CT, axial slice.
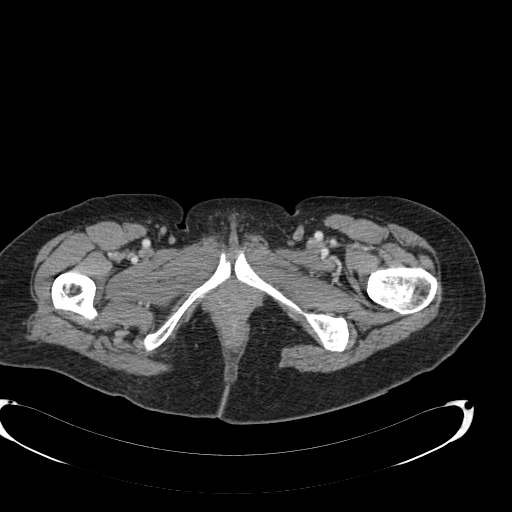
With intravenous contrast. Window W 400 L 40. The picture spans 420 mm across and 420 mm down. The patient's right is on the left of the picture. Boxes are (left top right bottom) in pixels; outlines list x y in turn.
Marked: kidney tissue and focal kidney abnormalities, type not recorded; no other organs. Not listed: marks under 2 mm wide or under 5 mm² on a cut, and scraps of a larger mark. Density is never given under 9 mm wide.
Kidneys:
No kidney is on this slice, which lies about 23 cm below the level of the kidneys.